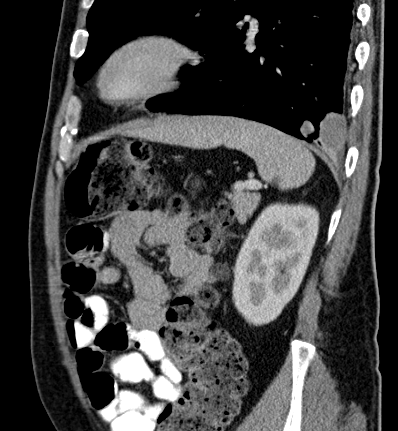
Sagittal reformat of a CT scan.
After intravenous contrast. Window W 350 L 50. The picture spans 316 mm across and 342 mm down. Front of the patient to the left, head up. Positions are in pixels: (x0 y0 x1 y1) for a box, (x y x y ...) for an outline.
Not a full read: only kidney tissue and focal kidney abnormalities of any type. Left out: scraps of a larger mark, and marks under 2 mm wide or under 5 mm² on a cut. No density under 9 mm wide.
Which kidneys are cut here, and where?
Left kidney tissue: outline (272 205 310 206 318 211 320 223 318 226 317 238 311 253 309 266 296 294 291 301 284 307 282 312 272 322 265 325 253 325 242 316 234 303 234 290 232 286 235 276 234 267 238 258 239 250 244 243 252 225 260 213 266 207).
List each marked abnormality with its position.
The left kidney shows no marked lesion here.